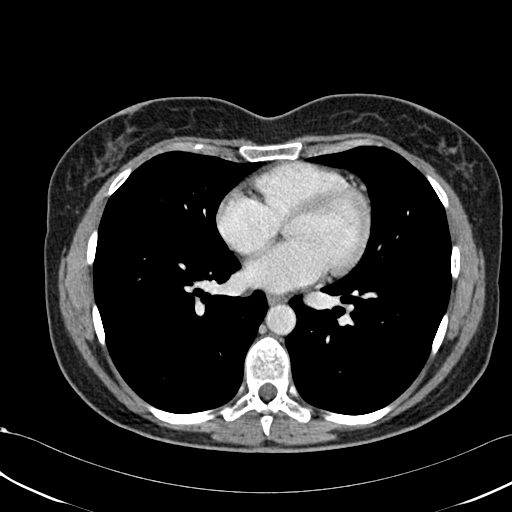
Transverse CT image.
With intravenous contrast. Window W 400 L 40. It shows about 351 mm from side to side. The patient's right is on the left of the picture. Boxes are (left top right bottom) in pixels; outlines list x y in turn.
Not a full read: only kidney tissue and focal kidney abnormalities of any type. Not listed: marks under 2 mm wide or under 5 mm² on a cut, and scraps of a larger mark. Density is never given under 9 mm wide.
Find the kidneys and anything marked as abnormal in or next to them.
This slice is roughly 9 cm above the level of the kidneys and shows no kidney.